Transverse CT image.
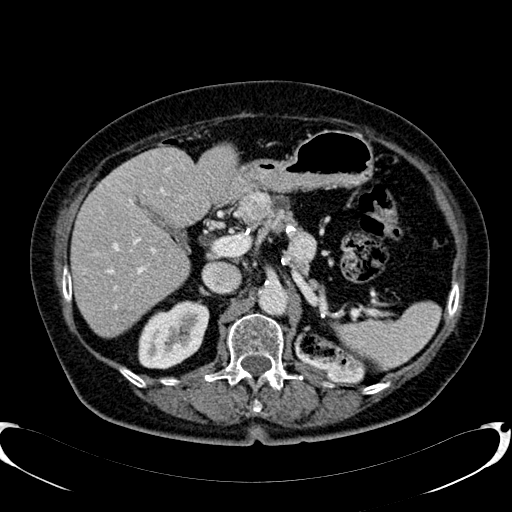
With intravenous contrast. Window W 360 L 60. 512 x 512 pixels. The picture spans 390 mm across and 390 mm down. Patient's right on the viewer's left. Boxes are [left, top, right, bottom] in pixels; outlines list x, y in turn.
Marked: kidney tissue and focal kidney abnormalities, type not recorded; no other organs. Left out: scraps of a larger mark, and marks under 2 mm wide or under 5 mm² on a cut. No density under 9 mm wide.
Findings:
Right kidney tissue: outline [185, 302, 198, 303, 199, 305, 205, 307, 208, 311, 209, 319, 205, 335, 203, 336, 201, 347, 196, 352, 185, 358, 179, 364, 170, 366, 169, 368, 147, 368, 140, 362, 139, 358, 140, 337, 142, 336, 144, 327, 159, 312, 170, 311, 173, 307], at the level of its upper pole. The left kidney is not seen on this cut.
The right kidney shows no marked focal abnormality here.